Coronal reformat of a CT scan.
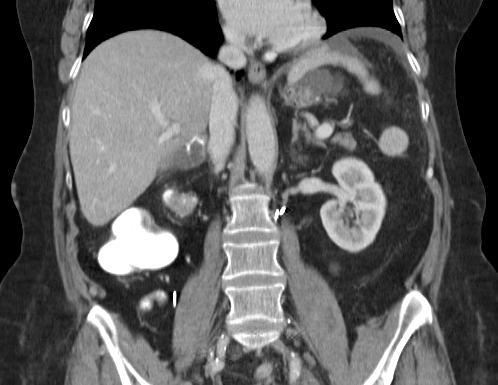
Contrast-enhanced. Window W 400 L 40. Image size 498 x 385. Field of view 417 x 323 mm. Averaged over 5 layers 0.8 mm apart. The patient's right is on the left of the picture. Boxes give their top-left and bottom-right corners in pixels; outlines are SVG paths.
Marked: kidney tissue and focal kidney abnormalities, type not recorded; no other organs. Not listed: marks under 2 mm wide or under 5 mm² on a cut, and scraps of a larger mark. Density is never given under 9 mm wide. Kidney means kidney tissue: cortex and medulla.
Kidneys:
The right kidney is not seen on this cut. The left renal parenchyma is at x1=318 y1=155 x2=388 y2=256.